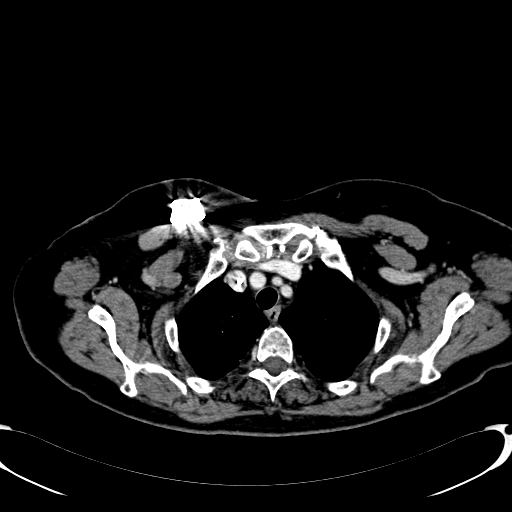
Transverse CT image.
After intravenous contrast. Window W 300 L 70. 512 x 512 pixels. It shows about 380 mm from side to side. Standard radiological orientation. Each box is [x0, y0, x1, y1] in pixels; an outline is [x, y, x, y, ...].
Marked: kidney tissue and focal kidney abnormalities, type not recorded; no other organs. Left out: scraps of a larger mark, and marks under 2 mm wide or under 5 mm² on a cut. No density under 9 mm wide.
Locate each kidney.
This slice is roughly 22 cm above the level of the kidneys and shows no kidney.
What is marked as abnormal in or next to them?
None.